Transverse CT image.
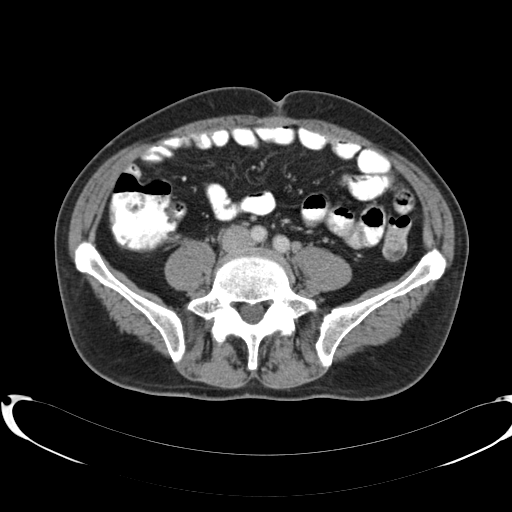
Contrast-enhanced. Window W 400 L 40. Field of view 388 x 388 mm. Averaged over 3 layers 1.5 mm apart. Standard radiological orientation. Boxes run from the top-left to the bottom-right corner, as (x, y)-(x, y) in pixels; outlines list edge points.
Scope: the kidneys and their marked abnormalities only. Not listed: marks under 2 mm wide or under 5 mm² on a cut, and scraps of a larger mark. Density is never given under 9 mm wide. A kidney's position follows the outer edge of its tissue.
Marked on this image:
The slice lies below the level of the kidneys, by less than 3 cm; no kidney tissue is cut.